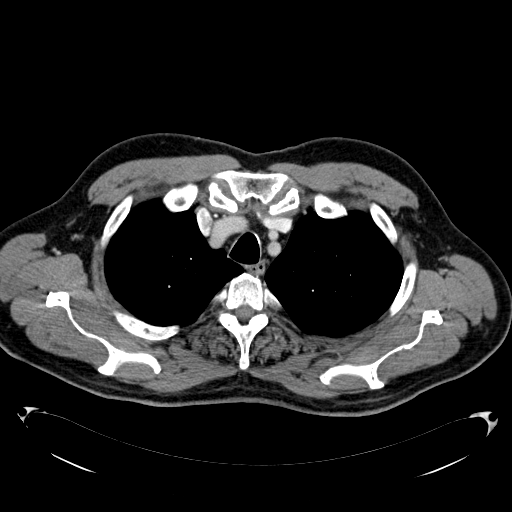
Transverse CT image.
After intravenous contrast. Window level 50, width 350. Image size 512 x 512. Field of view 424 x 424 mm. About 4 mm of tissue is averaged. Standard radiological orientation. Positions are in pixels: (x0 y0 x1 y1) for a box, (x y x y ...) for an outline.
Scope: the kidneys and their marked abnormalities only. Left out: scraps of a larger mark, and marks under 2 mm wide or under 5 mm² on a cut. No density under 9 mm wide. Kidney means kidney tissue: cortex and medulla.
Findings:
This slice is roughly 23 cm above the level of the kidney and shows no kidney.